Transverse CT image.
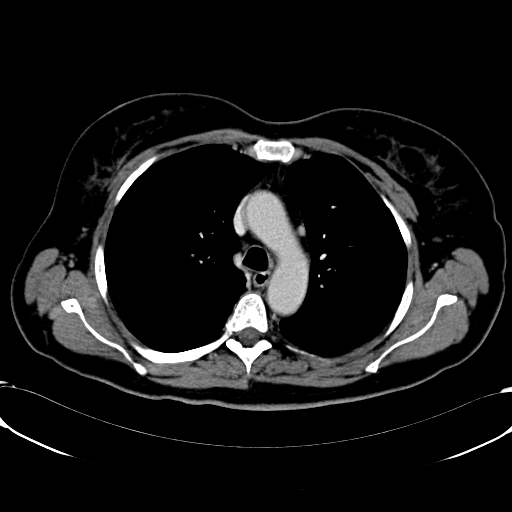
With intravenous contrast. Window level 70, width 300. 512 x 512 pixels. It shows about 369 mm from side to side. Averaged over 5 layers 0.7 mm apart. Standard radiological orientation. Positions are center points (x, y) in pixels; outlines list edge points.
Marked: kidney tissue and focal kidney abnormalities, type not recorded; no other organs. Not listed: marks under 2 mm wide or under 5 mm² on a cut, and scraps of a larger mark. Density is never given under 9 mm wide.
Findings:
The slice lies above the level of the kidneys, by about 17 cm; no kidney tissue is cut.